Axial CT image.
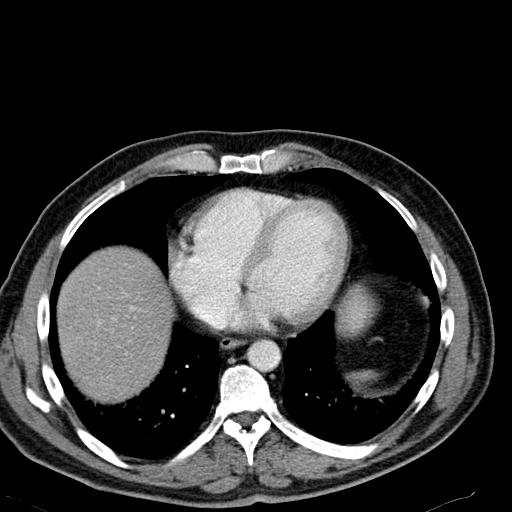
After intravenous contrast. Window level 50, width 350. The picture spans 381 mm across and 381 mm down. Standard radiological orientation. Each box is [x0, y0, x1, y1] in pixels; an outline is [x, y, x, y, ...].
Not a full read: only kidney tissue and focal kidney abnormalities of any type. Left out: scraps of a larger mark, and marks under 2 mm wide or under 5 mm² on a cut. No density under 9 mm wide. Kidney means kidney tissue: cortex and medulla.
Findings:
The slice lies above the level of the kidneys, by roughly 9 cm; no kidney tissue is cut.